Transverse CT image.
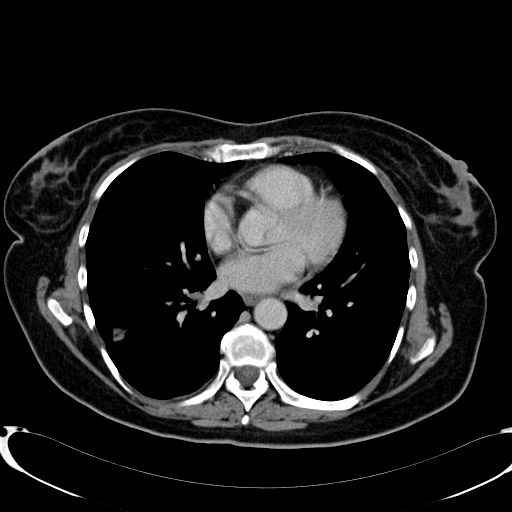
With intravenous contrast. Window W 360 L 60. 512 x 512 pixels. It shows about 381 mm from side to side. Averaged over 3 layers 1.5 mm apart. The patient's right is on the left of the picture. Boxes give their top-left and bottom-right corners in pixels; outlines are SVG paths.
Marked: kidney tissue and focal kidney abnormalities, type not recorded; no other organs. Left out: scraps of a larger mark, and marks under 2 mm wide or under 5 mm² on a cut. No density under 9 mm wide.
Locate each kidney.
No kidney is on this slice, which lies about 11 cm above the level of the kidneys.
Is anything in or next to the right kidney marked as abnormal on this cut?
No.
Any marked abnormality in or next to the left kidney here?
No.